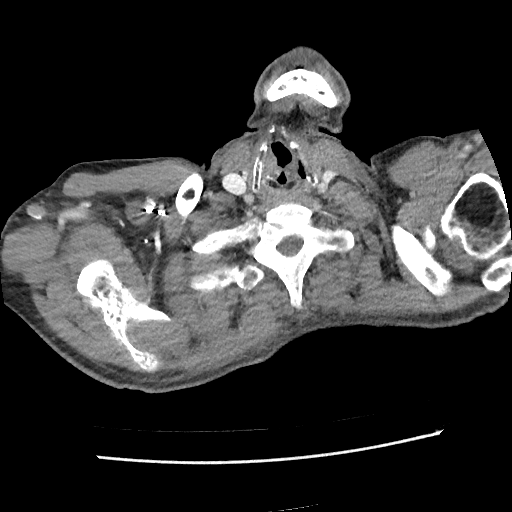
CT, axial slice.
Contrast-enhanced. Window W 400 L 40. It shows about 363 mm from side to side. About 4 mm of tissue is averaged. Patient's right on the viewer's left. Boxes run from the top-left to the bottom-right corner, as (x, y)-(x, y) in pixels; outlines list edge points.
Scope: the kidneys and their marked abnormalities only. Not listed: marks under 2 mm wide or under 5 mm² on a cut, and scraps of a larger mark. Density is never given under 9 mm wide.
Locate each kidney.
The slice lies above the level of the kidneys, by about 23 cm; no kidney tissue is cut.
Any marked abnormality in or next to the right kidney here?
No.
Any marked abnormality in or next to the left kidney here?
No.